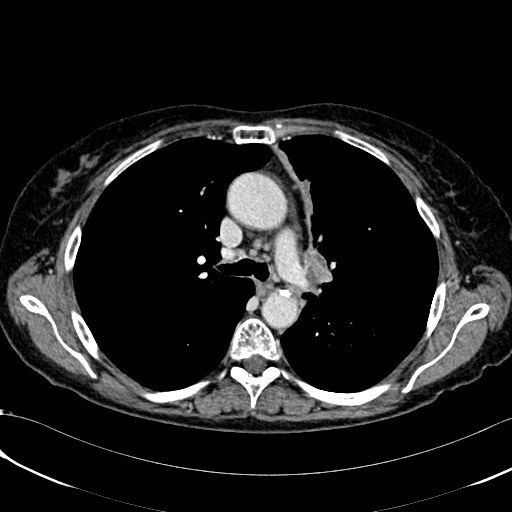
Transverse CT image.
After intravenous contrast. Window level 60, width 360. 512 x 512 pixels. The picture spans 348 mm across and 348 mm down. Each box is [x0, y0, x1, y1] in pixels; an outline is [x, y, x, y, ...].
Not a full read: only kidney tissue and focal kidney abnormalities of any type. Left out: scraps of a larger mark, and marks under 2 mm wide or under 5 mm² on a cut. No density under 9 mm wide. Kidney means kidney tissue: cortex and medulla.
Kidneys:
The slice lies above the level of the kidneys, by roughly 17 cm; no kidney tissue is cut.